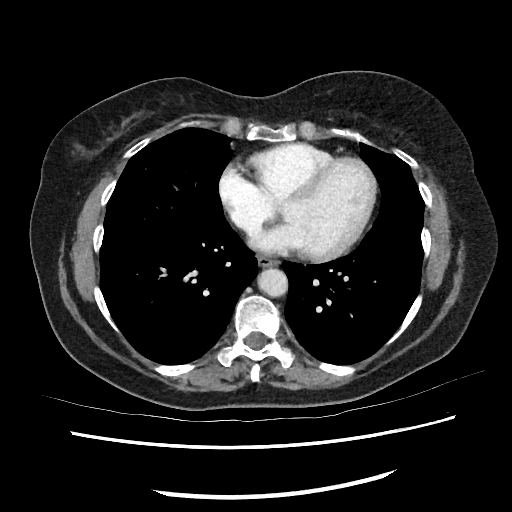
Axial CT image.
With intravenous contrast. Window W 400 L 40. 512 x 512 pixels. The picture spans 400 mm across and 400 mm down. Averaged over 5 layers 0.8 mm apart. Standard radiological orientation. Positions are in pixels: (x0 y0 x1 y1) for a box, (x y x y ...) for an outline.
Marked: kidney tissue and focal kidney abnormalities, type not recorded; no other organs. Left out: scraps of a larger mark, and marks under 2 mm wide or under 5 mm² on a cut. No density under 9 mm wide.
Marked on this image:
No kidney is on this slice, which lies about 7 cm above the level of the kidneys.